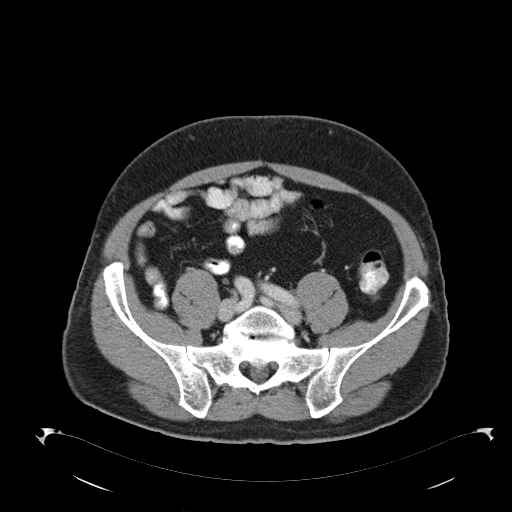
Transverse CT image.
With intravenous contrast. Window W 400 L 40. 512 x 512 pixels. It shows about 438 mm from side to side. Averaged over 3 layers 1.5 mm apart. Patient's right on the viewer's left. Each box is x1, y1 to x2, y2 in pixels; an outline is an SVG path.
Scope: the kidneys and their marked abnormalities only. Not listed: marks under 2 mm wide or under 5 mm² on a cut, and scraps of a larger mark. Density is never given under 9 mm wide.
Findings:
No kidney is on this slice, which lies roughly 6 cm below the level of the kidneys.